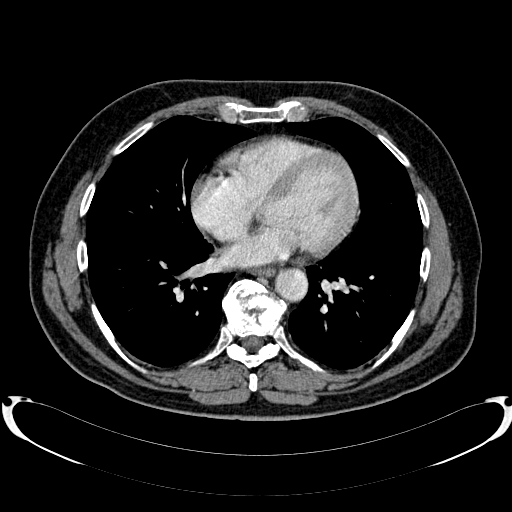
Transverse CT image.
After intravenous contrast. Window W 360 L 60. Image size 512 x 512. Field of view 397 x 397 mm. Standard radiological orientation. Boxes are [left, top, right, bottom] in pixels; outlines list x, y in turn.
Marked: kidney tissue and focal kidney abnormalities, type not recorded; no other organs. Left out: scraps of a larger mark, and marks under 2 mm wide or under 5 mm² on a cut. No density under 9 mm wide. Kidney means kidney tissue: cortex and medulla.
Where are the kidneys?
This slice is roughly 12 cm above the level of the kidneys and shows no kidney.
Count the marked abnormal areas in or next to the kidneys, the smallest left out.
None.